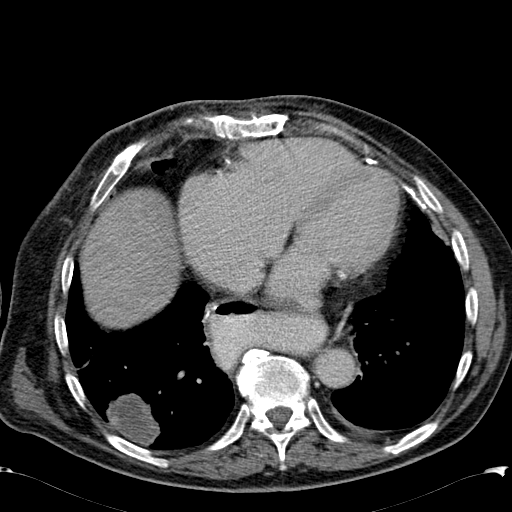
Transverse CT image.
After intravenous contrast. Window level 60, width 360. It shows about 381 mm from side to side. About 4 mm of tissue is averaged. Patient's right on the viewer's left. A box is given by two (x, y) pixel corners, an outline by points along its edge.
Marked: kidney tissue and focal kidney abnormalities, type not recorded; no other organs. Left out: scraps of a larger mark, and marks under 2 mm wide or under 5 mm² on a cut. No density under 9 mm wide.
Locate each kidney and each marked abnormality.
The slice lies above the level of the kidneys, by about 7 cm; no kidney tissue is cut.